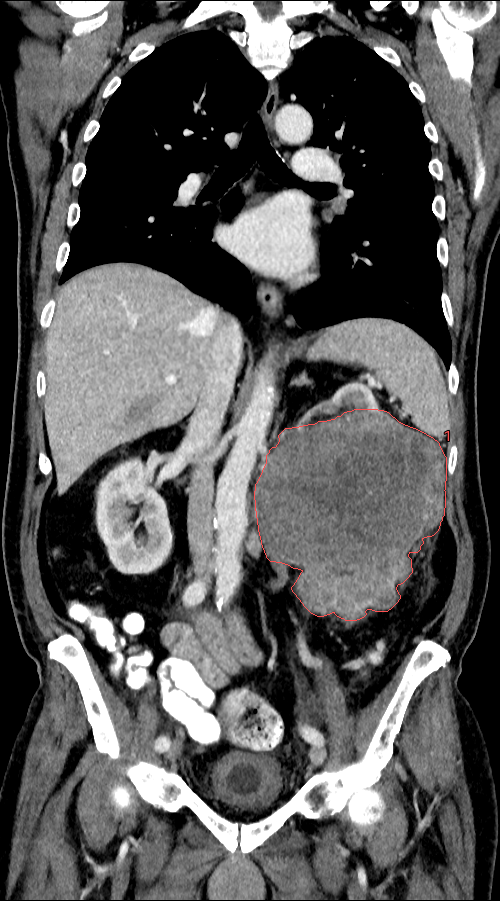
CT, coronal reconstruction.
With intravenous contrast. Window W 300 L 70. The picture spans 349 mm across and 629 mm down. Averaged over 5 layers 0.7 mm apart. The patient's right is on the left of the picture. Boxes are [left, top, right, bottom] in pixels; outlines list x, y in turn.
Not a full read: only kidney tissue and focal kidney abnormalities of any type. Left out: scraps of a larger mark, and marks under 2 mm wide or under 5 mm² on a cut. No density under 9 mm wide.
The right renal parenchyma is at [94, 457, 175, 577]. Left kidney tissue: outline [354, 381, 364, 384, 373, 391, 377, 403, 384, 411, 383, 412, 356, 411, 345, 414, 343, 417, 335, 421, 320, 423, 316, 426, 304, 427, 299, 429, 293, 428, 315, 405, 323, 400, 330, 398, 344, 385].
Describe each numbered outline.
1. 149 x 130 mm lesion of the left kidney, attenuation near 55 HU, similar to the adjacent parenchyma (45 HU).